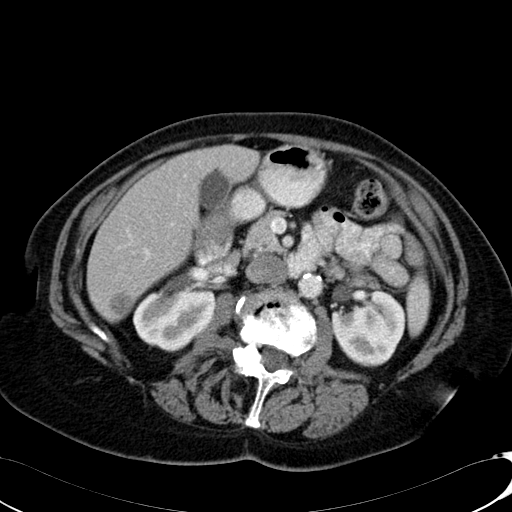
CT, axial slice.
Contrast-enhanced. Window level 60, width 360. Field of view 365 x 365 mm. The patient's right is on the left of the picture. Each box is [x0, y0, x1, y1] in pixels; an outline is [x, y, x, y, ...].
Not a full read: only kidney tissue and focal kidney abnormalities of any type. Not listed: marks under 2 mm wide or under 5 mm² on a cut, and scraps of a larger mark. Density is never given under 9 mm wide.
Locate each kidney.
Right kidney [131, 287, 217, 353], cut through its middle third. Left kidney [330, 290, 407, 368], cut through its middle third.
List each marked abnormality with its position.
No lesion is recorded in either kidney on this cut.